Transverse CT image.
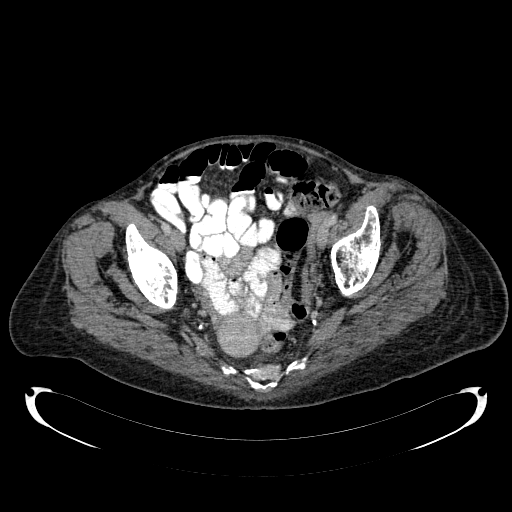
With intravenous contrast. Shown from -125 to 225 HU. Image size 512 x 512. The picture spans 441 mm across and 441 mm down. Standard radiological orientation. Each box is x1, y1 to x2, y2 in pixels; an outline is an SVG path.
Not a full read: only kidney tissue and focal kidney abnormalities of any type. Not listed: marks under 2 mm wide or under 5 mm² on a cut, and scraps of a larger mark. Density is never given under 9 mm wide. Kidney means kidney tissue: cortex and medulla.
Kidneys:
No kidney is on this slice, which lies roughly 8 cm below the level of the kidneys.